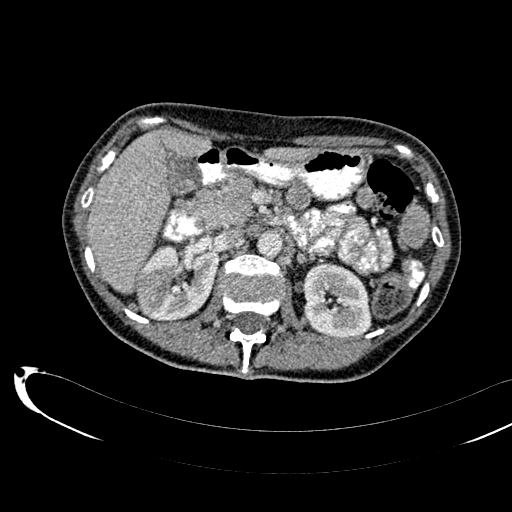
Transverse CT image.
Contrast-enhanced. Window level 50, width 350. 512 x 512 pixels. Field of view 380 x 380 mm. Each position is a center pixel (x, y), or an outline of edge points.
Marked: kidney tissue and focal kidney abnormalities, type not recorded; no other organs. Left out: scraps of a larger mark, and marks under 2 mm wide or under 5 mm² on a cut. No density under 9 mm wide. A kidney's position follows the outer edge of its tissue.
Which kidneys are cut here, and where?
Right kidney tissue: outline (163, 247) (172, 247) (175, 249) (175, 252) (177, 253) (179, 261) (179, 273) (178, 278) (175, 279) (172, 283) (176, 286) (182, 287) (183, 290) (184, 283) (185, 282) (189, 284) (191, 279) (193, 278) (193, 266) (195, 257) (201, 256) (203, 254) (208, 254) (210, 252) (215, 252) (218, 255) (217, 272) (213, 280) (212, 290) (210, 291) (202, 306) (189, 317) (182, 319) (171, 319) (168, 321) (156, 320) (151, 319) (140, 310) (139, 292) (137, 290) (141, 289) (142, 291) (164, 291) (172, 289) (165, 285) (169, 283) (168, 280) (166, 279) (168, 277) (167, 276) (151, 275) (146, 272) (144, 272) (139, 276) (140, 278) (137, 278) (141, 268) (146, 264) (150, 257) (158, 249). Left kidney tissue: outline (323, 264) (334, 264) (338, 265) (339, 267) (348, 269) (354, 275) (356, 275) (364, 284) (366, 293) (368, 294) (369, 312) (371, 313) (372, 319) (371, 329) (366, 333) (357, 335) (356, 337) (331, 337) (330, 335) (318, 333) (311, 327) (309, 322) (307, 321) (305, 317) (305, 307) (307, 302) (305, 296) (306, 276) (311, 269) (316, 267) (317, 265).
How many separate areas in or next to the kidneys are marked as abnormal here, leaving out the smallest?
One.
- Focal abnormality of the right kidney, lateral part, 28 x 16 mm, at center (153, 281); mean about 80 HU, similar to the adjacent parenchyma (95 HU).
No focal abnormality is recorded in the left kidney on this cut.